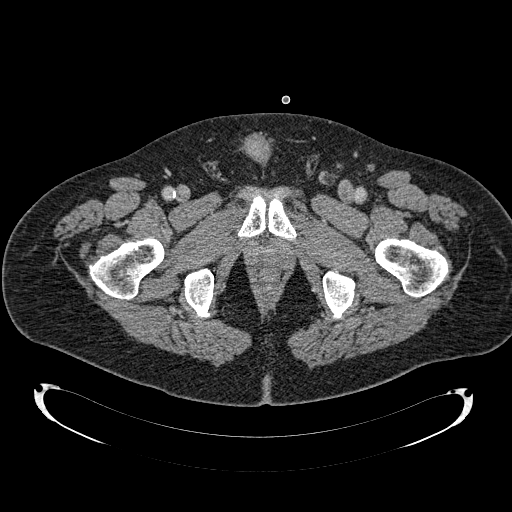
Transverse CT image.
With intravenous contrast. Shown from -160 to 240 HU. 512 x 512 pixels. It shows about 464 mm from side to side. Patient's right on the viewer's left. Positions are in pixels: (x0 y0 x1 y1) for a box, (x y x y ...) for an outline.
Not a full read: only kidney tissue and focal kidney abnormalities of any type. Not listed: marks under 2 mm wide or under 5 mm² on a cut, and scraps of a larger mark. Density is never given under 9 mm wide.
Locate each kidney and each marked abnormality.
This slice is about 22 cm below the level of the kidneys and shows no kidney.